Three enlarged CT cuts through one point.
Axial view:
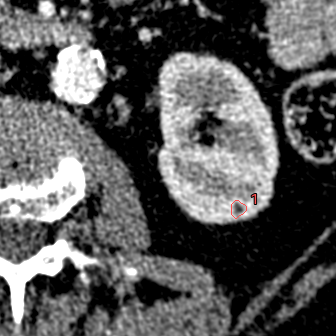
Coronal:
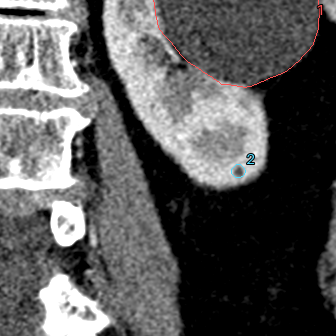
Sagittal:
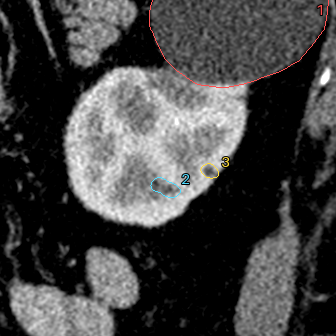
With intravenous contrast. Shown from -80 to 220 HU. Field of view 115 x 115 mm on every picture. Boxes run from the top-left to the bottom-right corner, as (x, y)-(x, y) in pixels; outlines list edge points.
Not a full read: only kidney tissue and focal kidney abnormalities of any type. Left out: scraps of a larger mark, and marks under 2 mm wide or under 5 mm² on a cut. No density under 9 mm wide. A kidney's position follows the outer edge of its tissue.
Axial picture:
Left kidney (156, 49)-(282, 228).
1. The left kidney has a lesion of 5 x 4 mm, posterior part.
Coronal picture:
Left kidney tissue: outline (104, 0) (156, 0) (161, 28) (188, 60) (187, 63) (172, 64) (170, 66) (173, 69) (185, 71) (191, 67) (191, 64) (195, 64) (224, 83) (246, 85) (254, 92) (264, 106) (267, 119) (267, 157) (266, 165) (261, 173) (252, 180) (240, 185) (227, 188) (211, 188) (201, 185) (180, 168) (177, 161) (160, 145) (142, 124) (116, 74) (114, 64) (105, 42) (105, 25) (103, 18) (partly outside the picture).
1. Lesion of the left kidney, partly outside the picture.
2. Lesion of the left kidney, under 5 mm on this cut.
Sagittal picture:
Left kidney tissue: outline (125, 65) (136, 67) (147, 65) (151, 68) (165, 68) (173, 66) (194, 81) (204, 84) (232, 85) (243, 82) (250, 82) (251, 84) (247, 95) (247, 115) (244, 132) (238, 146) (225, 167) (218, 172) (211, 166) (206, 167) (203, 170) (207, 175) (213, 177) (212, 184) (205, 192) (192, 200) (179, 214) (155, 228) (144, 228) (133, 224) (116, 222) (93, 212) (76, 194) (69, 173) (66, 136) (71, 117) (82, 98) (96, 83) (111, 71).
1. Lesion of the left kidney, cut off by the picture's edge.
2. Lesion of the left kidney, 9 x 4 mm.
3. Lesion of the left kidney, posterior part, 5 x 4 mm.
The lesion at (231, 200)-(247, 219) (axial), (231, 164)-(246, 178) (coronal) and (200, 163)-(219, 179) (sagittal) is one and the same: left kidney, 4 x 5 x 4 mm (transverse x AP x craniocaudal).